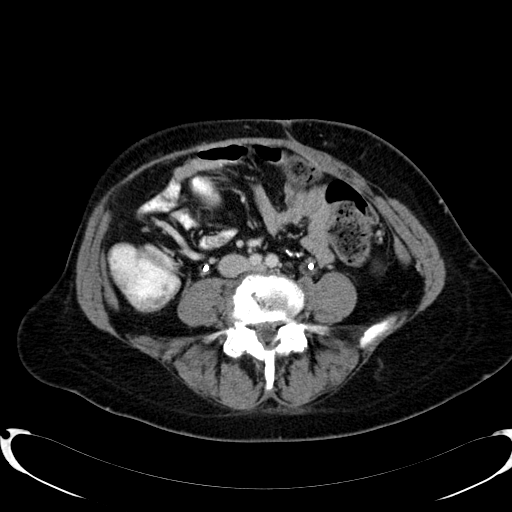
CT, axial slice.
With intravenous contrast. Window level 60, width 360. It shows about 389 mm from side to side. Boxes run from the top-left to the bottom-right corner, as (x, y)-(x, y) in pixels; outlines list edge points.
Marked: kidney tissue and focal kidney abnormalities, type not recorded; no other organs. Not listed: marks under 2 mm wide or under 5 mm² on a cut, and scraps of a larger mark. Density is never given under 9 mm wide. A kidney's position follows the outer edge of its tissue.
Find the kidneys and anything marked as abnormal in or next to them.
The slice lies below the level of the kidneys, by about 3 cm; no kidney tissue is cut.